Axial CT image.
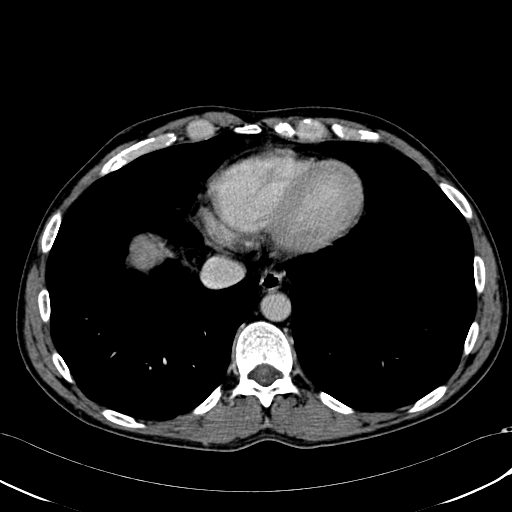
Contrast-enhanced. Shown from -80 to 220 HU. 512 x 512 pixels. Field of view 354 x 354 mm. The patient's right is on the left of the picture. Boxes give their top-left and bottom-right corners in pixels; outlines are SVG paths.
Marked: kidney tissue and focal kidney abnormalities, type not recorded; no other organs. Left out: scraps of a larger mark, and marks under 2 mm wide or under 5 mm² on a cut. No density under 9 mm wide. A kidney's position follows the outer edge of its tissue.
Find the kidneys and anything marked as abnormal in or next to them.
No kidney is on this slice, which lies roughly 7 cm above the level of the kidneys.